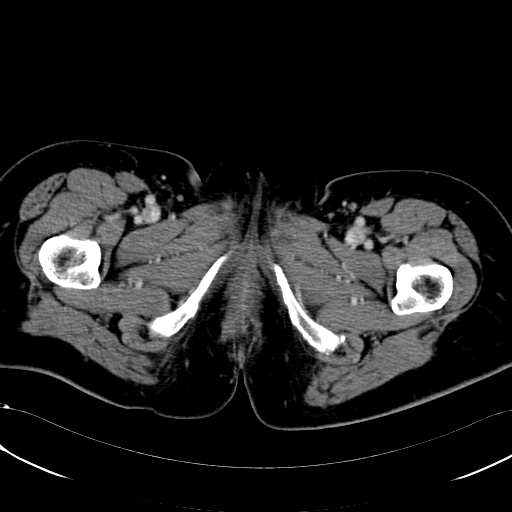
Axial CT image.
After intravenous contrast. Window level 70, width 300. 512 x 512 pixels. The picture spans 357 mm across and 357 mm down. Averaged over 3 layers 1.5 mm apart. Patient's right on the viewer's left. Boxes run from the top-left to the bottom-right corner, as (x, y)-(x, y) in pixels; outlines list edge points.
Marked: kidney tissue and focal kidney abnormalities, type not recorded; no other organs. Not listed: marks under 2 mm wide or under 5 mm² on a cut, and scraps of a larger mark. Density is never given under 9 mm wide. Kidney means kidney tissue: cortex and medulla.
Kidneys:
This slice is about 18 cm below the level of the kidneys and shows no kidney.